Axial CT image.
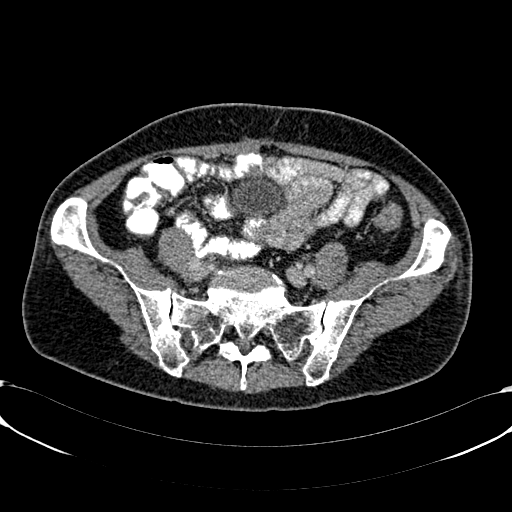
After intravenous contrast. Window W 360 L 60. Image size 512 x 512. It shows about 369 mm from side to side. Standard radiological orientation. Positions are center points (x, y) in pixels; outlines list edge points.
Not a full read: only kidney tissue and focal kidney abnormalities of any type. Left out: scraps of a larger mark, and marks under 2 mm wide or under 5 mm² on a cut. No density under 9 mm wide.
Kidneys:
This slice is about 7 cm below the level of the kidneys and shows no kidney.